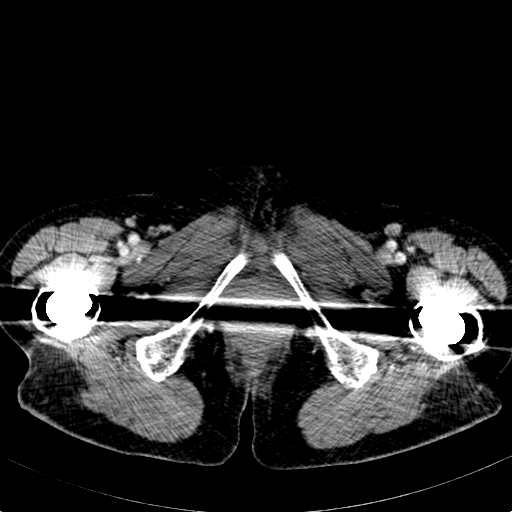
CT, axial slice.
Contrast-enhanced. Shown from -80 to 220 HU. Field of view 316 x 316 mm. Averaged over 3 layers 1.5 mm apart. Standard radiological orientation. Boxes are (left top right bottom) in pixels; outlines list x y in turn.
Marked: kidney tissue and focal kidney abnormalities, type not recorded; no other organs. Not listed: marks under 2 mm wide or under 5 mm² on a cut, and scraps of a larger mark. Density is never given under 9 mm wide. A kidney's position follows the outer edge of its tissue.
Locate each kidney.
The slice lies below the level of the kidneys, by about 21 cm; no kidney tissue is cut.
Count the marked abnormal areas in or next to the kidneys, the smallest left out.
None.